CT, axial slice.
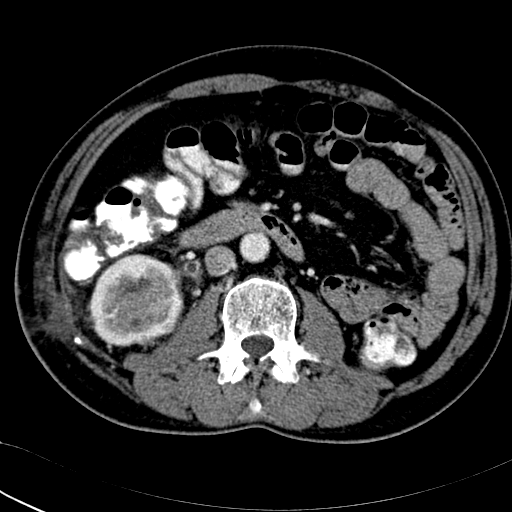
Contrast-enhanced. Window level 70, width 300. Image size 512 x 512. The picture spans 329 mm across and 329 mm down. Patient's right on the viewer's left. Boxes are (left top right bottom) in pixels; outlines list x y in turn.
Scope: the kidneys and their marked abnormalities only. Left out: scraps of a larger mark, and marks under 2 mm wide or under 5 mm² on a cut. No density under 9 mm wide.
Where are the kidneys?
Right kidney tissue: outline (130 256 142 256 150 259 159 260 160 262 165 263 166 266 169 269 170 268 174 273 175 272 176 288 179 291 181 298 181 313 178 320 169 330 169 333 167 330 164 332 167 334 160 335 163 336 156 336 156 338 153 340 143 340 134 344 118 344 114 341 104 338 95 330 94 321 91 315 91 303 100 278 113 265), cut through its lower third. The left kidney is not seen on this cut.
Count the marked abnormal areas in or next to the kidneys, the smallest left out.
One.
The right kidney has a lesion of 49 x 39 mm, outline (148 272 155 272 160 274 163 277 163 280 169 283 172 289 171 296 174 297 174 302 170 313 166 317 167 319 162 323 147 330 125 332 124 330 114 330 111 328 107 328 107 319 109 317 112 317 116 313 115 311 117 311 119 308 118 306 111 313 103 311 103 305 106 300 109 286 111 284 115 285 120 280 120 277 123 275 128 275 134 279 140 279); mean about 70 HU, darker than the nearby kidney tissue (about 155 HU).